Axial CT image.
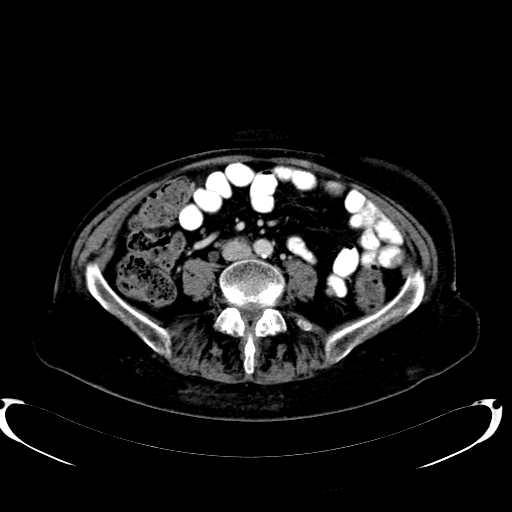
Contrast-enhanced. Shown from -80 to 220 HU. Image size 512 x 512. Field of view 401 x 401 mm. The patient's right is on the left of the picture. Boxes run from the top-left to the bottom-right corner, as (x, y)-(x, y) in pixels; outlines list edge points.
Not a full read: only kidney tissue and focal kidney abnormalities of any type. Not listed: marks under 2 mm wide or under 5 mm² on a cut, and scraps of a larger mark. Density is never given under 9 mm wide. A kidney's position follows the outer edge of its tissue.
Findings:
This slice is less than 3 cm below the level of the kidneys and shows no kidney.